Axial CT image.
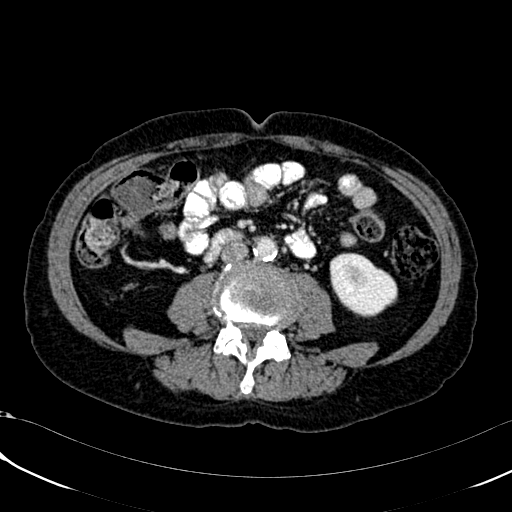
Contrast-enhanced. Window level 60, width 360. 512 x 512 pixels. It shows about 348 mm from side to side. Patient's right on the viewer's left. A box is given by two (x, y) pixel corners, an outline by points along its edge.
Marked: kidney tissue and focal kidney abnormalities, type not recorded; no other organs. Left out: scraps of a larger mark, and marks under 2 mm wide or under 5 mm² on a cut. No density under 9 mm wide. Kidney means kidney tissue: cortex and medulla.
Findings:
This cut lies at the very end of the right kidney. The left renal parenchyma is at (329, 252)-(399, 318); the slice crosses its lower pole.
No focal abnormality is marked in the left kidney on this image.